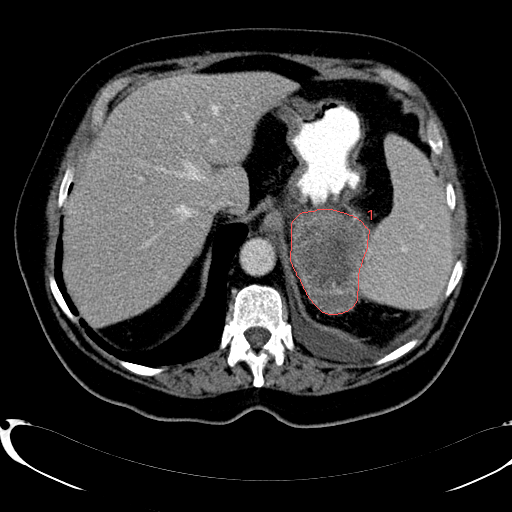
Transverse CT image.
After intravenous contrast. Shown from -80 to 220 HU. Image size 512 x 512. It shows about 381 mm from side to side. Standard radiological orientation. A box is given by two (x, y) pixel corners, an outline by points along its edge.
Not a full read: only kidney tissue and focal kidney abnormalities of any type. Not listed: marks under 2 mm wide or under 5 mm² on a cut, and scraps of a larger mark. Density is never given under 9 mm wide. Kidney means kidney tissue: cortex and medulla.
No right kidney on this image. No left kidney tissue is outlined on this cut, only the mass.
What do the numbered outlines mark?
1. 79 x 61 mm mass next to the left kidney, more likely arising from the adrenal gland than from the kidney; mean about 50 HU.